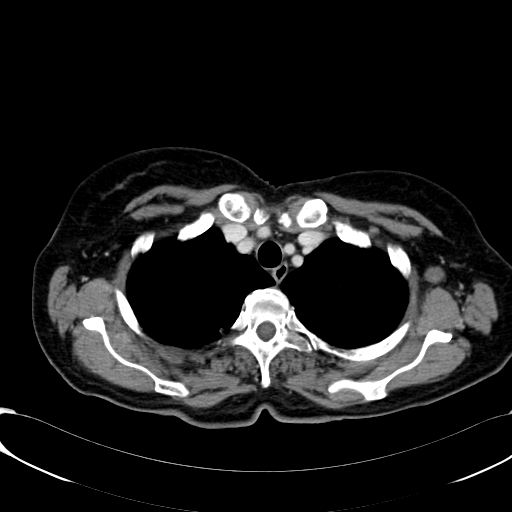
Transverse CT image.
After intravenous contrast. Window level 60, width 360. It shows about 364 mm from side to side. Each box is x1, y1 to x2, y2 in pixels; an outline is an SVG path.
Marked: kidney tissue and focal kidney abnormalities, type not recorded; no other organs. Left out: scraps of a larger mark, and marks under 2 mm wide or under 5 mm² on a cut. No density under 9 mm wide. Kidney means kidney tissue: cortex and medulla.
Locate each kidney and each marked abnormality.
This slice is about 25 cm above the level of the kidneys and shows no kidney.